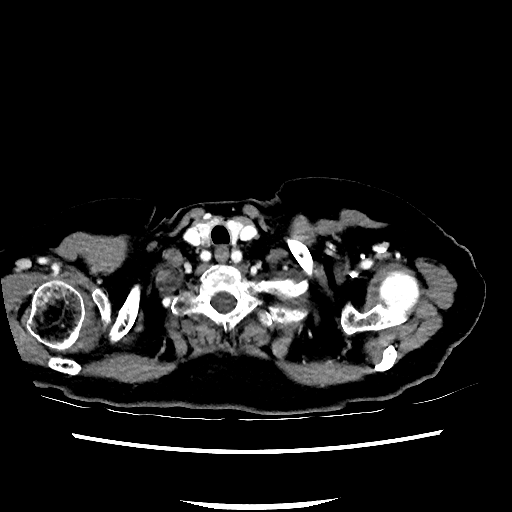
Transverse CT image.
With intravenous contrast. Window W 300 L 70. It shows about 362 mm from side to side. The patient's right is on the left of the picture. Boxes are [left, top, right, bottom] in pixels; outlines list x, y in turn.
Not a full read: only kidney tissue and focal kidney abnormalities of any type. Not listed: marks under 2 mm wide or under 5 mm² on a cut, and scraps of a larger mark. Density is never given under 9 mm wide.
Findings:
No kidney is on this slice, which lies about 27 cm above the level of the kidneys.